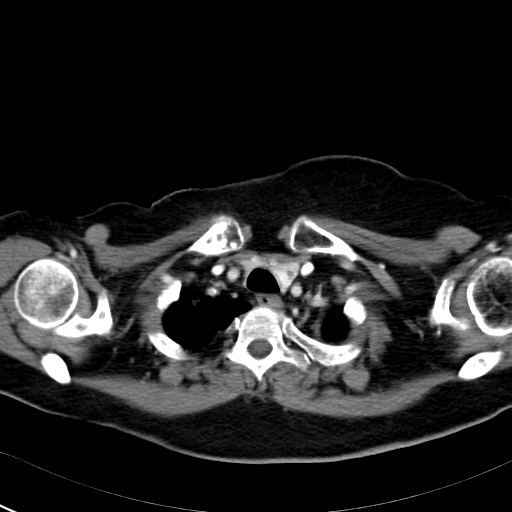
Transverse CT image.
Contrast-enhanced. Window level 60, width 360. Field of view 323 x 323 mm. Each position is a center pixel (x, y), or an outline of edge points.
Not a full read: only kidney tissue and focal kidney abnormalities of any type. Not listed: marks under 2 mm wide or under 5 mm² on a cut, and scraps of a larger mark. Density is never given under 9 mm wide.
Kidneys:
This slice is roughly 25 cm above the level of the kidneys and shows no kidney.